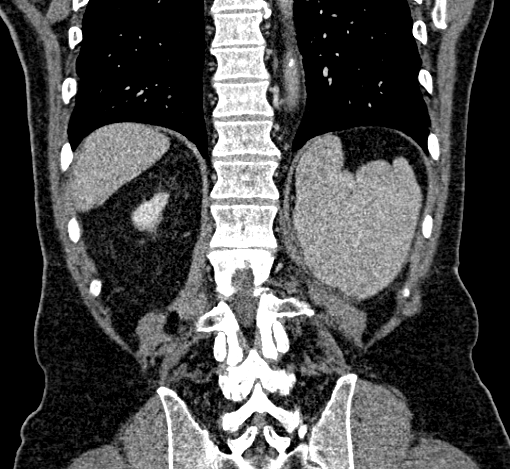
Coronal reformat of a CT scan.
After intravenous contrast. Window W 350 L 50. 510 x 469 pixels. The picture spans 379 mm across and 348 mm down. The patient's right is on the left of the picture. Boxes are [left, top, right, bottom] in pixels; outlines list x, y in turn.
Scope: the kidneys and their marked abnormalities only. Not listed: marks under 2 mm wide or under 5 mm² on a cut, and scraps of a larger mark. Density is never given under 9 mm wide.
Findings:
The right renal parenchyma is at [131, 192, 168, 233]. No left kidney on this image.
No lesion is recorded in the right kidney on this cut.